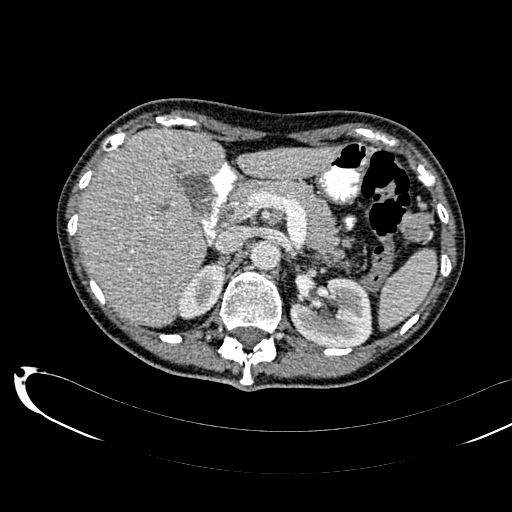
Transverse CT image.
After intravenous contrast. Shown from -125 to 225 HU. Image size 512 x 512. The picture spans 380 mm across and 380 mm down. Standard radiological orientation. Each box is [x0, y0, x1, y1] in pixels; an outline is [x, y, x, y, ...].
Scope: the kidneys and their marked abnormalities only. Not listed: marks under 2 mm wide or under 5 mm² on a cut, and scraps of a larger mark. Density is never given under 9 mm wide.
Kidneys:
Right kidney tissue: outline [207, 265, 217, 265, 224, 271, 224, 279, 220, 295, 218, 296, 216, 303, 206, 313, 185, 318, 177, 310, 178, 299, 181, 297, 181, 292, 183, 288, 190, 281, 191, 278, 197, 273, 199, 269, 206, 267], cut through its upper pole. Left kidney tissue: outline [331, 279, 353, 280, 354, 282, 360, 284, 368, 294, 369, 305, 371, 306, 372, 315, 372, 333, 371, 337, 362, 344, 356, 346, 340, 347, 319, 345, 316, 342, 307, 340, 303, 337, 296, 330, 294, 323, 292, 322, 291, 306, 294, 303, 300, 303, 301, 305, 309, 306, 311, 309, 317, 311, 317, 313, 319, 315, 322, 315, 324, 318, 334, 317, 334, 315, 337, 313, 338, 306, 326, 284], cut through its interpolar region.
No lesion is recorded in either kidney on this cut.